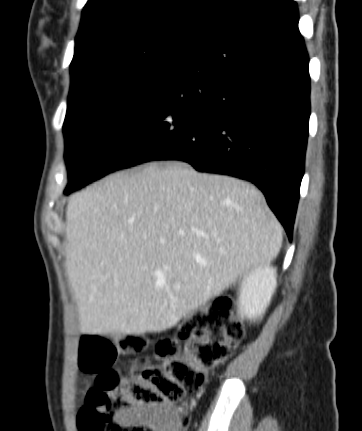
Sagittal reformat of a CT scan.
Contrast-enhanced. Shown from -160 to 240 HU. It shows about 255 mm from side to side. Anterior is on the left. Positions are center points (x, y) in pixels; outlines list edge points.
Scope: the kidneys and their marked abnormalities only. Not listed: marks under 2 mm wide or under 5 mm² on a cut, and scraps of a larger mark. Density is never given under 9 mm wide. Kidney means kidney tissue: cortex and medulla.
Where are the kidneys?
Right kidney tissue: outline (263, 265) (270, 265) (274, 267) (276, 271) (275, 289) (270, 303) (261, 318) (257, 320) (242, 318) (238, 313) (236, 302) (238, 299) (239, 287) (243, 276) (254, 268).
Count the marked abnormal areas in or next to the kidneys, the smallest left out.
None.
No lesion is recorded in the right kidney on this cut.